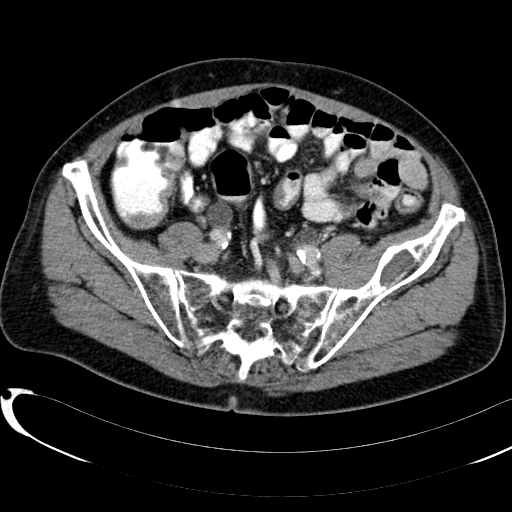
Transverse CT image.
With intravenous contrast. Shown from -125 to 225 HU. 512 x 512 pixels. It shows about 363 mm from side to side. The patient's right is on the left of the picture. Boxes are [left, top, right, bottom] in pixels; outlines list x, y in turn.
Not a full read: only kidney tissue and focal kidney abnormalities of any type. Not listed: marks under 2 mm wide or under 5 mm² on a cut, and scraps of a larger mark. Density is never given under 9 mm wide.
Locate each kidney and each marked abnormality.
The slice lies below the level of the kidneys, by about 4 cm; no kidney tissue is cut.